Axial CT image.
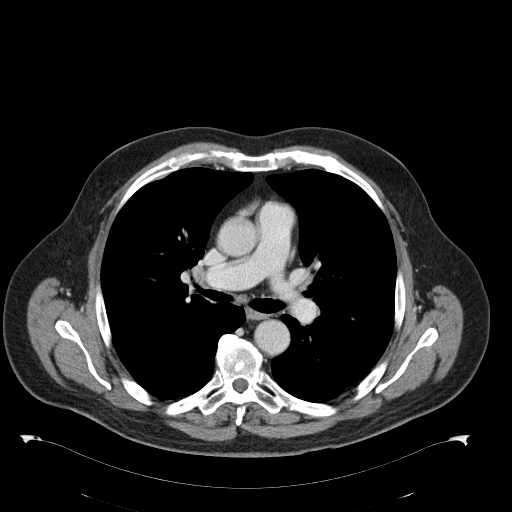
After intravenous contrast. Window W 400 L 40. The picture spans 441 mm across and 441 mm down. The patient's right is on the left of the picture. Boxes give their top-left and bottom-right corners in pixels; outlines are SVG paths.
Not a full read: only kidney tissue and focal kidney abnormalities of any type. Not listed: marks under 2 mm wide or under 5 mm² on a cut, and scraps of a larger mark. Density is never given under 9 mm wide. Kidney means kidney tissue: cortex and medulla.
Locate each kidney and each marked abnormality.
No kidney is on this slice, which lies roughly 12 cm above the level of the kidneys.